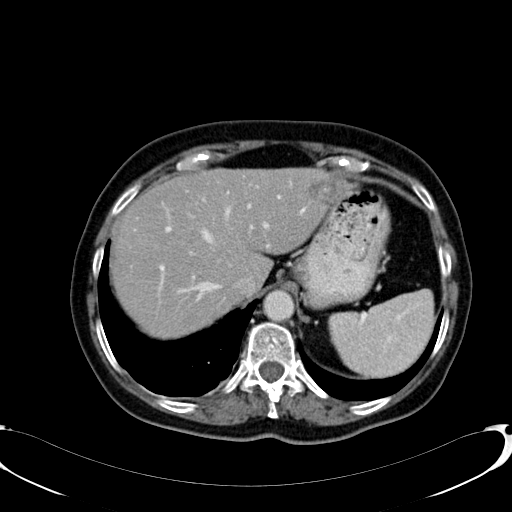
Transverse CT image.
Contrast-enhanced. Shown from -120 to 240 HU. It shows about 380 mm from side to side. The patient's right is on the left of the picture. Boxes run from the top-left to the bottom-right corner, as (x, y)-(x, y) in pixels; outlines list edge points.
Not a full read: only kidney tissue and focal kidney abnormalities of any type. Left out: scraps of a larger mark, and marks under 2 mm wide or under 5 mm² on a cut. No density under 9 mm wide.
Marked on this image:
No kidney is on this slice, which lies about 3 cm above the level of the kidneys.